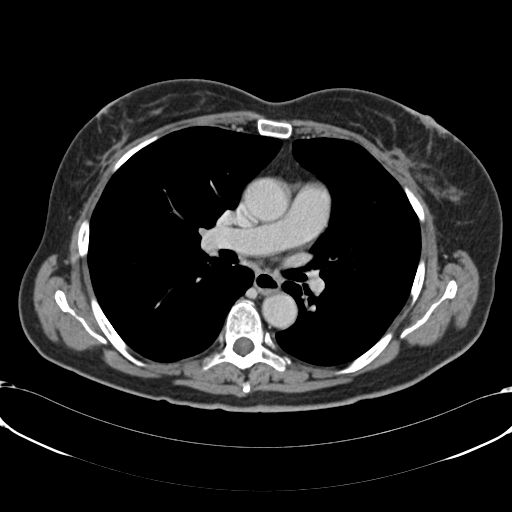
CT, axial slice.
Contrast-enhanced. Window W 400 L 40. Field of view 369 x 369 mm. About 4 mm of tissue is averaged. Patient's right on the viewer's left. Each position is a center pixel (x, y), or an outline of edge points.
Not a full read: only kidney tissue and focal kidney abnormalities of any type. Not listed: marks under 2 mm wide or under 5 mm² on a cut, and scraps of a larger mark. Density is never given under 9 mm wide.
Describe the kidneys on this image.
The slice lies above the level of the kidneys, by about 14 cm; no kidney tissue is cut.